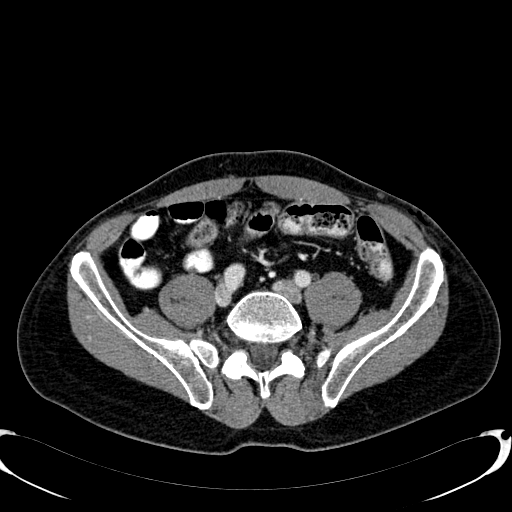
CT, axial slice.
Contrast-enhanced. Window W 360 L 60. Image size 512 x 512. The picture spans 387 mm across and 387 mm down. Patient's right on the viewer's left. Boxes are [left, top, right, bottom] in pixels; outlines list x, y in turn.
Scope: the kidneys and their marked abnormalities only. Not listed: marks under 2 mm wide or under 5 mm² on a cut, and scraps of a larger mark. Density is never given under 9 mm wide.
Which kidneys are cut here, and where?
The slice lies below the level of the kidney, by about 10 cm; no kidney tissue is cut.
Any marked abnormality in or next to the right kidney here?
No.
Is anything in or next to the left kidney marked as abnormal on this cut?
No.